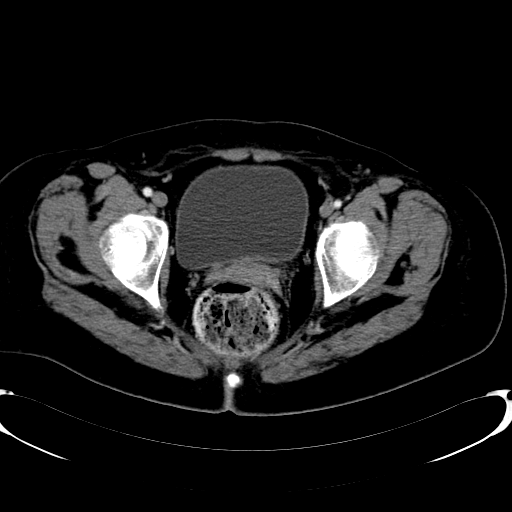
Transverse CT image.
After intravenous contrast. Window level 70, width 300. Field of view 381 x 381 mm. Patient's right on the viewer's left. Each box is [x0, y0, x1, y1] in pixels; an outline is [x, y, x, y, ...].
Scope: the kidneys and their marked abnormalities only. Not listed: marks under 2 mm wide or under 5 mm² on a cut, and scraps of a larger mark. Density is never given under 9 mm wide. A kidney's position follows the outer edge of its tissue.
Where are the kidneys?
The slice lies below the level of the kidneys, by roughly 15 cm; no kidney tissue is cut.
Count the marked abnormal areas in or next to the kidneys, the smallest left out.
None.